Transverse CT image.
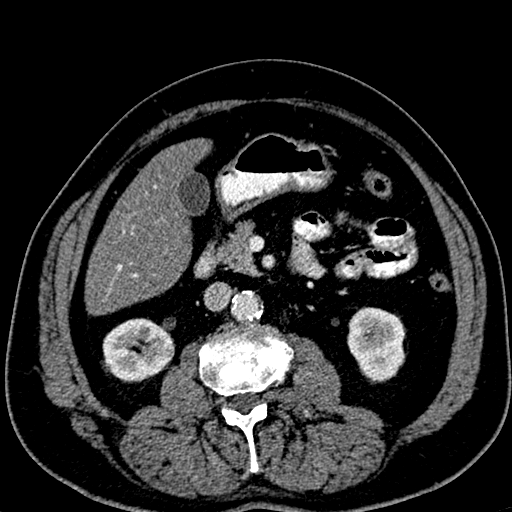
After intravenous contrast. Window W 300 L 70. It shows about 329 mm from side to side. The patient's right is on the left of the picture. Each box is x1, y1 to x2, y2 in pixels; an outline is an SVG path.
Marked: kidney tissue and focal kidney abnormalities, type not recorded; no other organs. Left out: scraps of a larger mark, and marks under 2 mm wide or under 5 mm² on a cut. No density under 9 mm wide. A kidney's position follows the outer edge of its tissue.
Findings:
Right kidney tissue: outline M132 319H148L151 324L169 336L174 345V357L171 363L161 372L155 375L144 377L136 381H128L116 376L110 371L104 356V339L118 326Z, cut through its lower third. Left kidney tissue: outline M366 308H376L390 313L393 316L400 319L399 321L403 328V364L398 367L396 372L392 376L384 380L368 377L362 371L355 359V356L349 348L350 324L353 318L358 314L357 313L360 310Z, at the level of its lower third.
The left kidney shows no marked lesion here.